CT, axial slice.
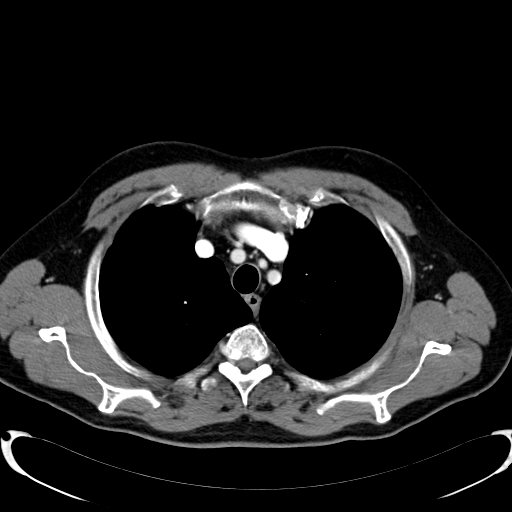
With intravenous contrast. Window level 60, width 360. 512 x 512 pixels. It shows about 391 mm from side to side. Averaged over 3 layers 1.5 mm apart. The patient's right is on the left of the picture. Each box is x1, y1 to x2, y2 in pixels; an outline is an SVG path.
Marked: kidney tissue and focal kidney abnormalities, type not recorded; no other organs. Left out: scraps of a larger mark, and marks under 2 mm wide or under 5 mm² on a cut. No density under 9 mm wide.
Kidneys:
The slice lies above the level of the kidney, by about 26 cm; no kidney tissue is cut.